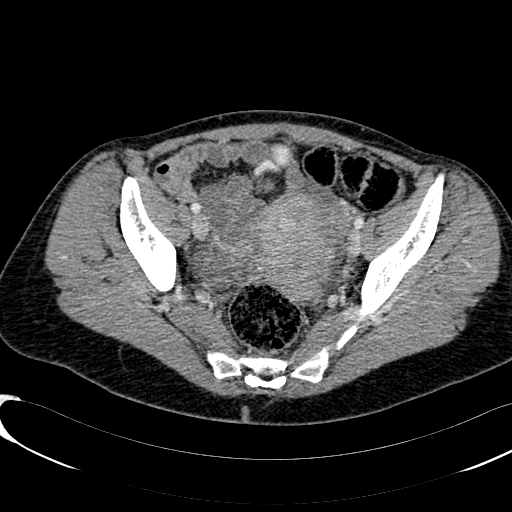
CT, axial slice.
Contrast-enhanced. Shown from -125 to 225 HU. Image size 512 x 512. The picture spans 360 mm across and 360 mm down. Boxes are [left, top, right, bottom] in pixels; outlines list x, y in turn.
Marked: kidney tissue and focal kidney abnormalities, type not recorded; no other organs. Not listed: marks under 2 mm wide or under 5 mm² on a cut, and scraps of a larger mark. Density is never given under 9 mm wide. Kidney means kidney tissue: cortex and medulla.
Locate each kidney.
No kidney is on this slice, which lies roughly 11 cm below the level of the kidneys.
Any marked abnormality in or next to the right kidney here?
No.
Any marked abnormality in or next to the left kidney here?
No.